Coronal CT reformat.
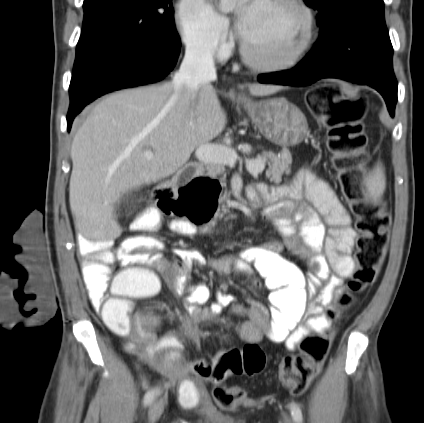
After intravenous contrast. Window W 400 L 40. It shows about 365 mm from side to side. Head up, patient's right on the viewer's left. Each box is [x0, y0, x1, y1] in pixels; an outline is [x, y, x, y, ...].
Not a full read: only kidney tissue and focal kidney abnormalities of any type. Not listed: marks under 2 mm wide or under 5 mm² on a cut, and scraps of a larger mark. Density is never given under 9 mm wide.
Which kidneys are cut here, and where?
On the right, this cut meets only the lesion; it joins the kidney tissue on other slices. The left kidney is not seen on this cut.
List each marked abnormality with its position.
The right kidney has a lesion of 25 x 16 mm, outline [143, 194, 146, 194, 150, 198, 147, 199, 145, 202, 143, 202, 139, 206, 135, 213, 130, 214, 127, 216, 126, 215, 127, 210, 124, 204, 123, 197, 126, 195, 142, 195]; mean about -10 HU.